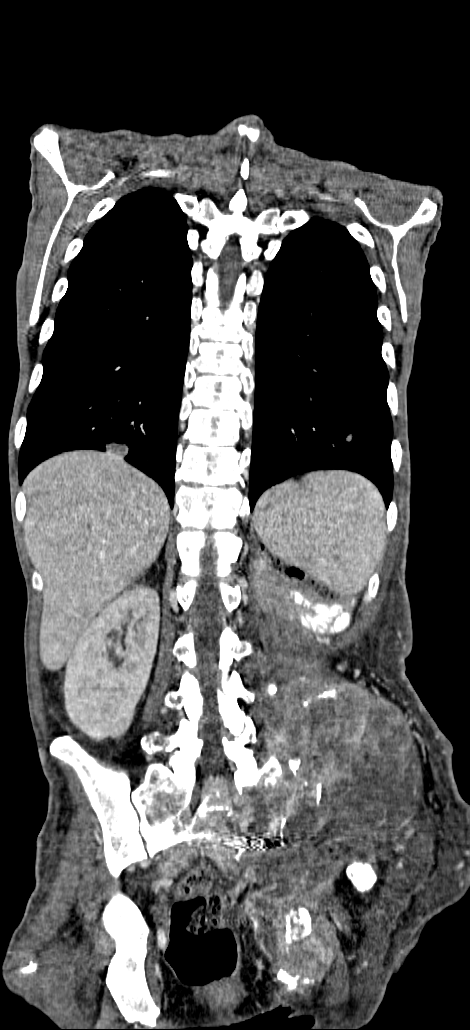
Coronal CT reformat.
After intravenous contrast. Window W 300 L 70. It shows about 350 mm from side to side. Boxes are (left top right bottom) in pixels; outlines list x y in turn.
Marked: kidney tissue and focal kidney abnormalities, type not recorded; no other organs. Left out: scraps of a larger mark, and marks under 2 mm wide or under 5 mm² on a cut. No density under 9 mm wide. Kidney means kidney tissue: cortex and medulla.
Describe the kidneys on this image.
Right kidney (63 585 162 740). The left renal fossa holds no kidney.
The right kidney shows no marked lesion here.